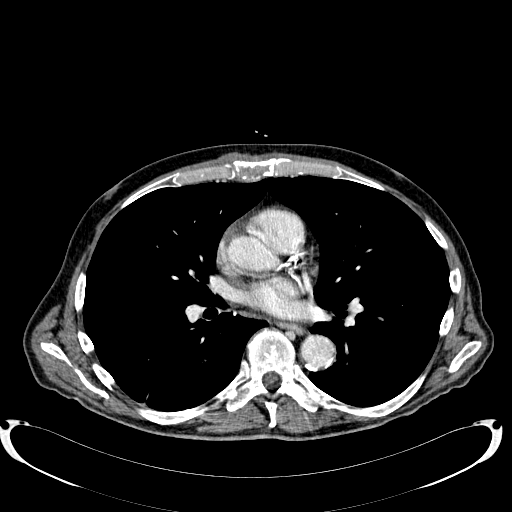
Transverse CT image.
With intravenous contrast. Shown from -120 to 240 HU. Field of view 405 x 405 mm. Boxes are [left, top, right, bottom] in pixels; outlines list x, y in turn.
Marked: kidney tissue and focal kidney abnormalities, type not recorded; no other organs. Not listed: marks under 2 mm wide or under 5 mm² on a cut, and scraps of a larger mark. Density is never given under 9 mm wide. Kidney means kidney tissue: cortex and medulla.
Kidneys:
The slice lies above the level of the kidney, by about 15 cm; no kidney tissue is cut.